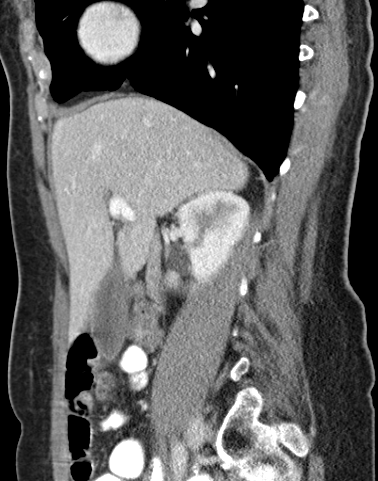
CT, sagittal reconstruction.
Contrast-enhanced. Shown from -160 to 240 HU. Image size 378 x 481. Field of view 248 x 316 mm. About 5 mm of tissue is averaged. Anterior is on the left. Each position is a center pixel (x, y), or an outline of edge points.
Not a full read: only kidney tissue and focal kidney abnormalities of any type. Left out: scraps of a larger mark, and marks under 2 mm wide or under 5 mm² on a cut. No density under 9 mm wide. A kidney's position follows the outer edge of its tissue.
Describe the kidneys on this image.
Right kidney tissue: in two parts, center (173, 279) and outline (215, 191) (226, 191) (242, 197) (250, 207) (250, 220) (247, 224) (247, 229) (242, 233) (231, 254) (221, 268) (209, 280) (198, 283) (190, 272) (190, 258) (182, 241) (167, 232) (178, 218) (177, 212) (182, 205) (199, 194).
The right kidney shows no marked abnormality here.